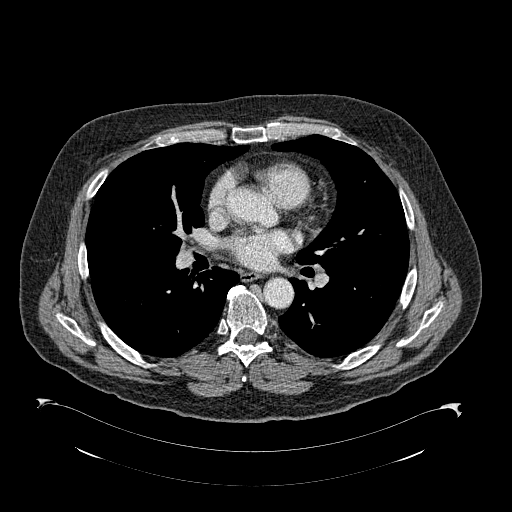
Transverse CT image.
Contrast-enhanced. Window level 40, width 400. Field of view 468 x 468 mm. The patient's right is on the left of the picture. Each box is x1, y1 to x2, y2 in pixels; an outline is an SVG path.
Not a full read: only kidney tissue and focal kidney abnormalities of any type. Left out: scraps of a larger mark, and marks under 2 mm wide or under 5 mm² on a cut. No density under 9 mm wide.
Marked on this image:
The slice lies above the level of the kidneys, by roughly 13 cm; no kidney tissue is cut.